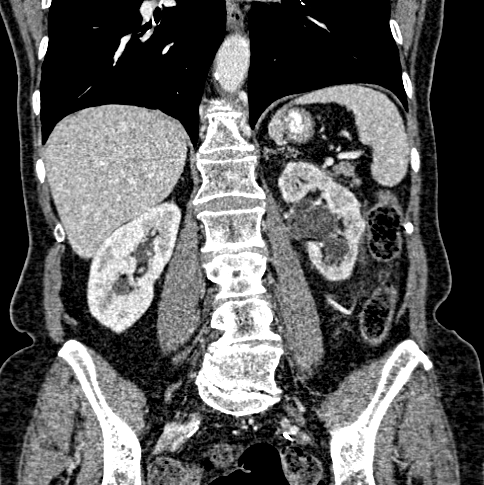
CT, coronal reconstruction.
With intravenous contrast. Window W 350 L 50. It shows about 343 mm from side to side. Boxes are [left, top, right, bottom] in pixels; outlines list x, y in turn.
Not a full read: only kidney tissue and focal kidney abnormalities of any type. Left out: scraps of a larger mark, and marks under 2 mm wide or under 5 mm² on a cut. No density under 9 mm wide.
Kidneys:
Right kidney tissue: outline [165, 202, 173, 202, 181, 212, 181, 219, 178, 227, 177, 238, 175, 241, 173, 252, 167, 264, 162, 270, 161, 274, 154, 282, 153, 298, 144, 314, 130, 327, 120, 332, 114, 331, 111, 328, 102, 324, 95, 317, 89, 307, 89, 303, 87, 300, 87, 287, 90, 278, 90, 270, 92, 268, 93, 259, 95, 257, 95, 252, 104, 240, 117, 229, 135, 219, 149, 209, 152, 209]. Left kidney tissue: outline [292, 161, 309, 161, 318, 167, 325, 168, 339, 183, 347, 187, 356, 196, 360, 203, 361, 214, 363, 215, 367, 224, 360, 244, 360, 251, 358, 253, 357, 262, 354, 266, 353, 272, 350, 277, 344, 281, 330, 282, 324, 278, 309, 258, 307, 247, 309, 242, 323, 243, 324, 246, 322, 249, 322, 257, 329, 261, 337, 261, 346, 251, 346, 240, 344, 237, 343, 221, 337, 218, 329, 209, 327, 206, 327, 202, 320, 190, 310, 191, 297, 203, 285, 202, 282, 198, 281, 191, 279, 189, 279, 177, 286, 164].
No focal abnormality is marked in either kidney on this image.